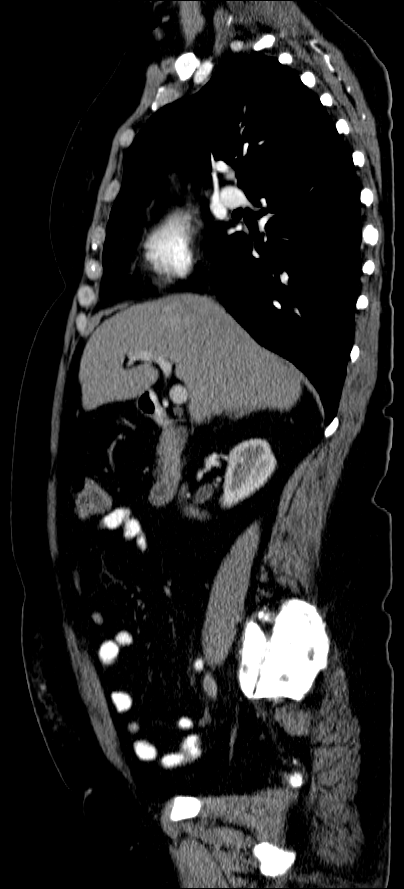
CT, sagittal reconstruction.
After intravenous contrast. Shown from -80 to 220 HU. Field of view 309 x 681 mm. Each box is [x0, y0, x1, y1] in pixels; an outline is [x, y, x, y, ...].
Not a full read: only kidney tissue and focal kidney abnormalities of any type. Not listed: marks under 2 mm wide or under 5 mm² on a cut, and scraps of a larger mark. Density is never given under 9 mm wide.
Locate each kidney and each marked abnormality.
Right kidney [220, 437, 278, 510].
No focal abnormality is marked in the right kidney on this image.